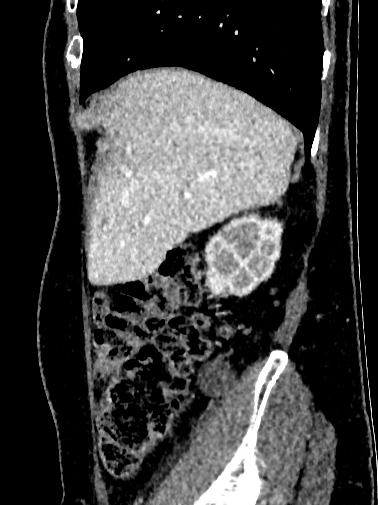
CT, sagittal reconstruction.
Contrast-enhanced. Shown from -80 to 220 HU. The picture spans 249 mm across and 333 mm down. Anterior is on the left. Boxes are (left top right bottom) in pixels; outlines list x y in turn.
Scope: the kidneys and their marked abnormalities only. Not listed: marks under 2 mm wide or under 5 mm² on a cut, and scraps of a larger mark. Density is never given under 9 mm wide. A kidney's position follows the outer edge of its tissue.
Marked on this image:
Right kidney tissue: (203 212 286 299).
The right kidney shows no marked lesion here.